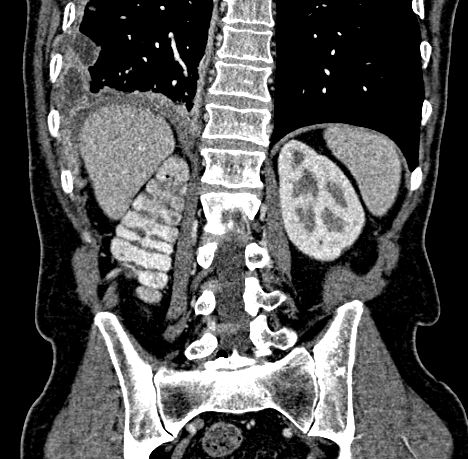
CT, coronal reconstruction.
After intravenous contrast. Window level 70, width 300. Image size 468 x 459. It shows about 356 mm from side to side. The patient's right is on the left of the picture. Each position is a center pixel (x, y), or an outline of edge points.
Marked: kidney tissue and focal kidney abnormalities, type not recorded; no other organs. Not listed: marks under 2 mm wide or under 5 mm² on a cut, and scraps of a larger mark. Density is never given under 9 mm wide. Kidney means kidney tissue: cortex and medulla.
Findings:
The right kidney is not seen on this cut. Left kidney tissue: outline (292, 139) (303, 141) (320, 155) (325, 156) (334, 164) (337, 165) (338, 168) (349, 180) (363, 208) (364, 226) (362, 232) (354, 244) (350, 248) (346, 249) (341, 256) (334, 260) (322, 261) (316, 258) (309, 257) (297, 248) (288, 238) (288, 234) (284, 226) (283, 213) (281, 211) (280, 203) (279, 155) (281, 148) (284, 144).